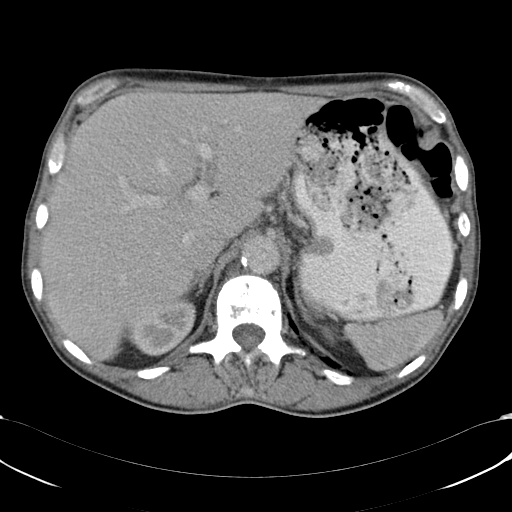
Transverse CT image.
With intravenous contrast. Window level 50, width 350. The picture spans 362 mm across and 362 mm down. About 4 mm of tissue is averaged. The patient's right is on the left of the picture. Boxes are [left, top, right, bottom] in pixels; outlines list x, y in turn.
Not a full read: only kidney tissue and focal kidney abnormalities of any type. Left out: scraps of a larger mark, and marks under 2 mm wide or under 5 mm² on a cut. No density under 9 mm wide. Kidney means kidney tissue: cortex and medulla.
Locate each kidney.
The right renal parenchyma is at [128, 299, 196, 357], at the level of its upper pole. The left kidney ends at about this level.
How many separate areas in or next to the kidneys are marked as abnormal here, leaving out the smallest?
None.
No focal abnormality is marked in the right kidney on this image.